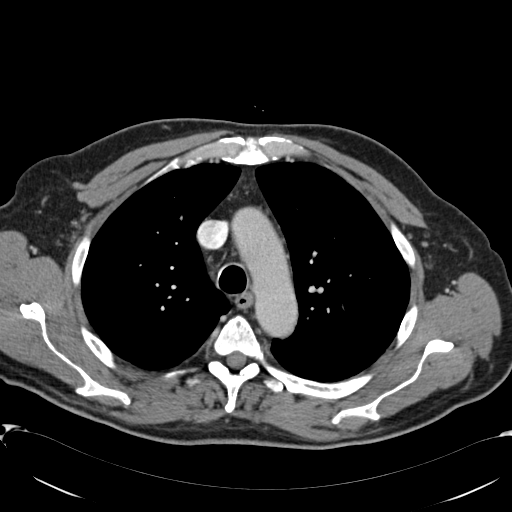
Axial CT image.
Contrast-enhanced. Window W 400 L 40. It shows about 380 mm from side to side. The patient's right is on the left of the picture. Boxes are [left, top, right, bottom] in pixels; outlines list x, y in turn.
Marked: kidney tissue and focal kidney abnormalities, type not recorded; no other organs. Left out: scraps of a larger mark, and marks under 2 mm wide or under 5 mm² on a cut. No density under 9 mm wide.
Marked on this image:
No kidney is on this slice, which lies about 21 cm above the level of the kidney.